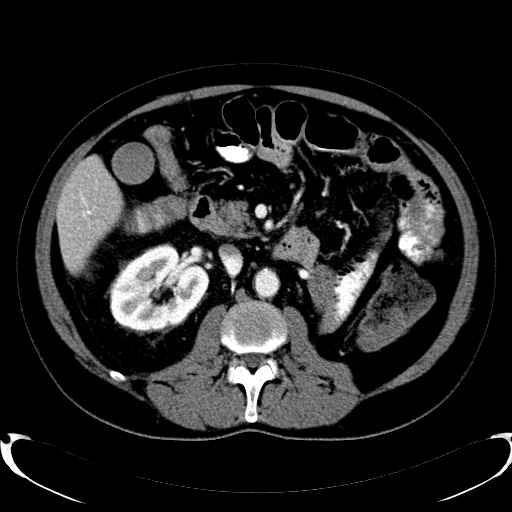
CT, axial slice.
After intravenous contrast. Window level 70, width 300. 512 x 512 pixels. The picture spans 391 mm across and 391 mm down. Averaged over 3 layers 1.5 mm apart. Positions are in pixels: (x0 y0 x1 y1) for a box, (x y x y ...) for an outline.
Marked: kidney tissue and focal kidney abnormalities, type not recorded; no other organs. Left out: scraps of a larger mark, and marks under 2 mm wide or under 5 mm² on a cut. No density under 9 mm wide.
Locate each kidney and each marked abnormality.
Right kidney (109 244 212 333), cut through its mid portion. The left kidney is absent.
0.5 x 0.5 cm abnormality of the right kidney, posterior part, at (165 320 173 328).